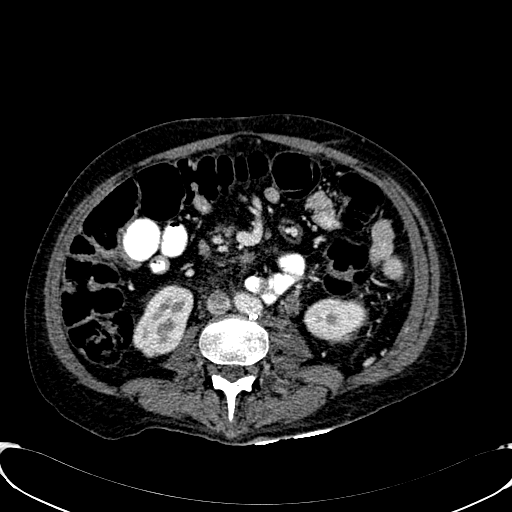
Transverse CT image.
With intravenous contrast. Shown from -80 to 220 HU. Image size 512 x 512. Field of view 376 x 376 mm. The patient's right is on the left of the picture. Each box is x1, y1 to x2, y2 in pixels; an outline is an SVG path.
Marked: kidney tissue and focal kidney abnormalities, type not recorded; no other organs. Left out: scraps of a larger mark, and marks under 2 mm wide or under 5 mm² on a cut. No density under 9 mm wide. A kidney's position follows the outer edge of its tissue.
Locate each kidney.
Right kidney tissue: x1=131 y1=284 x2=194 y2=358, cut through its lower pole. Left kidney tissue: x1=303 y1=298 x2=367 y2=341, at the level of its lower pole.
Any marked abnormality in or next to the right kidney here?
No. No lesion is recorded in the right kidney on this cut.
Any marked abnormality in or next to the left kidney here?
No. No lesion is recorded in the left kidney on this cut.